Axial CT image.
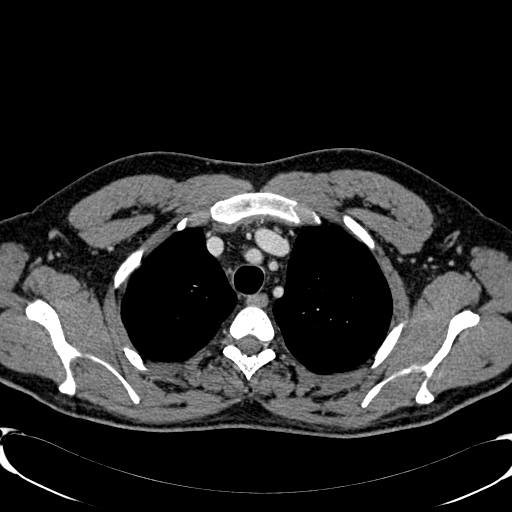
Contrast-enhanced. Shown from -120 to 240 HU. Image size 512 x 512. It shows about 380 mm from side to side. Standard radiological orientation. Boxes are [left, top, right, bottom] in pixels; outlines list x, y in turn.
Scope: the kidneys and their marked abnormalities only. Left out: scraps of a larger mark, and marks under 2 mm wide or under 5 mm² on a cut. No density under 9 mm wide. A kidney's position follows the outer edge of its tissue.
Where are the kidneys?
This slice is about 21 cm above the level of the kidneys and shows no kidney.
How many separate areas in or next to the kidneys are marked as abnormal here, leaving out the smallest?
None.